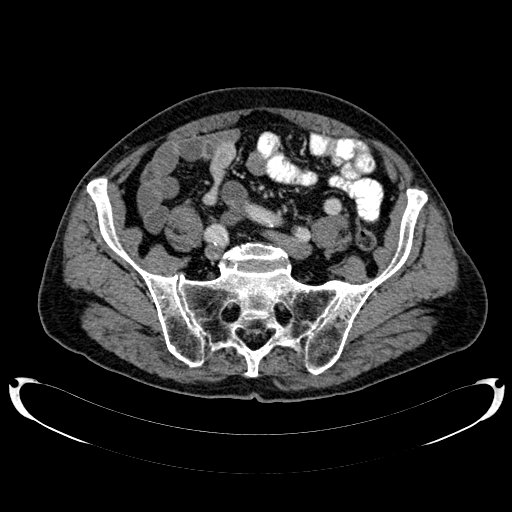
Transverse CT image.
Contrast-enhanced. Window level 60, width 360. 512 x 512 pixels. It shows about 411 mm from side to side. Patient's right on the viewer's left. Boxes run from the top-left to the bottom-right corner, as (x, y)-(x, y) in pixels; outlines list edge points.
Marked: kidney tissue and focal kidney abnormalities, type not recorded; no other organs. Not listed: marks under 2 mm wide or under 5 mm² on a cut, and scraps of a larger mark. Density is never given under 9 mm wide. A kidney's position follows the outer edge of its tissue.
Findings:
No kidney is on this slice, which lies roughly 6 cm below the level of the kidneys.